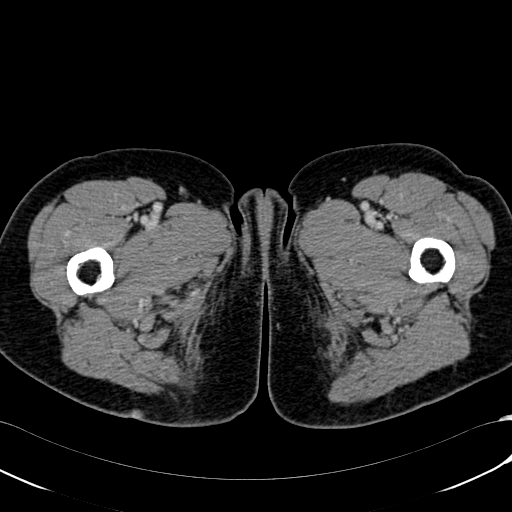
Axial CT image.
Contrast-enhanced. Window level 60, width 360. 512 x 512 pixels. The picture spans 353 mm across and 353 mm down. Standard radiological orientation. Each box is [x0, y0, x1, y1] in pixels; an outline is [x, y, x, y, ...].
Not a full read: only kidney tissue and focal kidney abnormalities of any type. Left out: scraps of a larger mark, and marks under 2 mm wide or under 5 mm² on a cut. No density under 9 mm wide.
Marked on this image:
This slice is roughly 24 cm below the level of the kidneys and shows no kidney.